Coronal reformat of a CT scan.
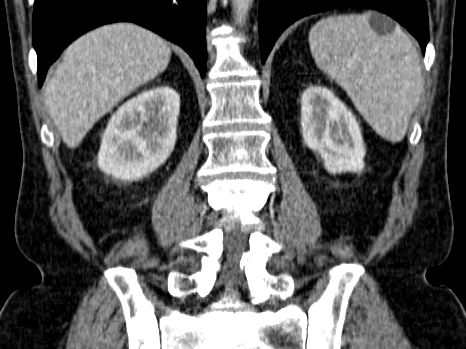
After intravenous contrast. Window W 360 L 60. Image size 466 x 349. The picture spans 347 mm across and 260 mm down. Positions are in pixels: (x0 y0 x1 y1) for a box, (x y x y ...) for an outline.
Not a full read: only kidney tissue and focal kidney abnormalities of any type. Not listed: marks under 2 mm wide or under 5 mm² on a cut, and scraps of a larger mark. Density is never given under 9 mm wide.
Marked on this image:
Right kidney (96 85 182 183). Left kidney (299 83 367 175).
No focal abnormality is marked in either kidney on this image.